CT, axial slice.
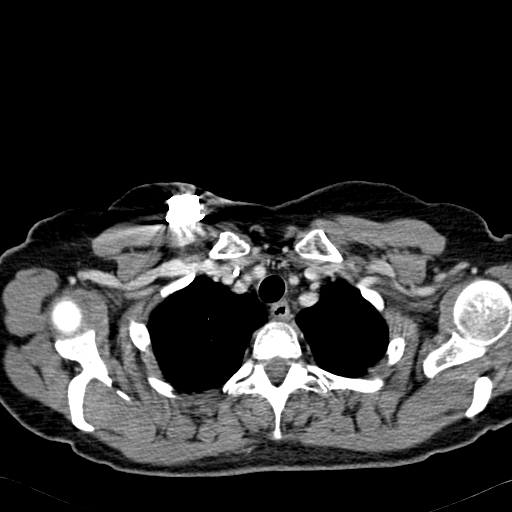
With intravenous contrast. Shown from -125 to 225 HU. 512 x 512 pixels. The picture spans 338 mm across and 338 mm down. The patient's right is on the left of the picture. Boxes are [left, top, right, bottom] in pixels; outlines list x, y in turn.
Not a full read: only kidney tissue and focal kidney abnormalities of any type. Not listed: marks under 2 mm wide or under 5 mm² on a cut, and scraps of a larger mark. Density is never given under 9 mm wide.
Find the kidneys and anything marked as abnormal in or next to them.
No kidney is on this slice, which lies roughly 21 cm above the level of the kidneys.